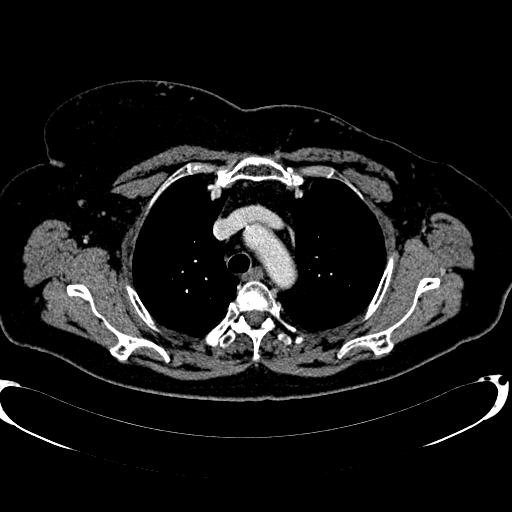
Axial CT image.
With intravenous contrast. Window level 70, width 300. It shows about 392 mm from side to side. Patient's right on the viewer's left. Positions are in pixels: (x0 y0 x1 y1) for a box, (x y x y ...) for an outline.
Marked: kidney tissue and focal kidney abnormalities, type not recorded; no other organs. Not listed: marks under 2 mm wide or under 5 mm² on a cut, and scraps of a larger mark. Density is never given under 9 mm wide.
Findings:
The slice lies above the level of the kidneys, by roughly 18 cm; no kidney tissue is cut.